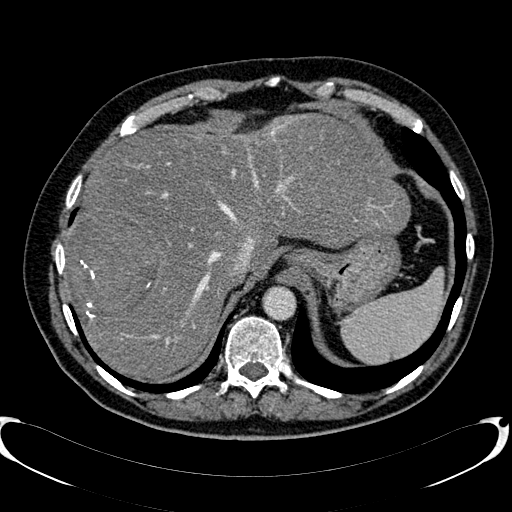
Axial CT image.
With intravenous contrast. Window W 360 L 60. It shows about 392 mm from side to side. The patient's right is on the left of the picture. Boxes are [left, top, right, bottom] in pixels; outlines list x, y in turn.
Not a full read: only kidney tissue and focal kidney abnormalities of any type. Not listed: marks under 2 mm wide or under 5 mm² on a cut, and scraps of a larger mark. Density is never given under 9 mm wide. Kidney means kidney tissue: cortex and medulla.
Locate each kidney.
No kidney is on this slice, which lies about 3 cm above the level of the kidneys.
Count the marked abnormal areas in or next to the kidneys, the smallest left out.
None.